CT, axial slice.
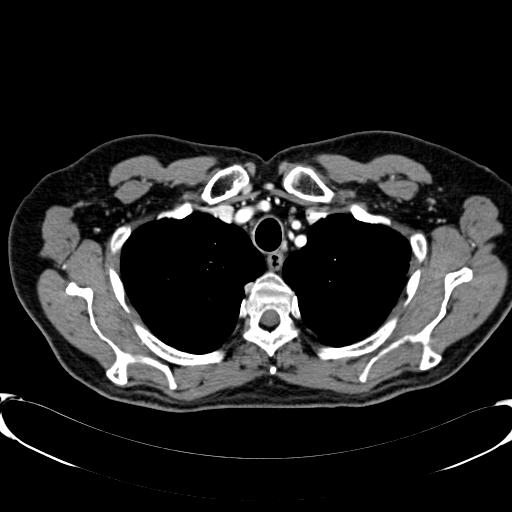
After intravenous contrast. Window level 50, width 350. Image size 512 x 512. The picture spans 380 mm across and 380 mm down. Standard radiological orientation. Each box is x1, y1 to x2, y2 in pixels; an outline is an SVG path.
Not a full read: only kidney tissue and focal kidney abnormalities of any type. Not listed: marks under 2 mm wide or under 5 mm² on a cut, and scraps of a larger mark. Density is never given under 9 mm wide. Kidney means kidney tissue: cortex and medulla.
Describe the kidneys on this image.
The slice lies above the level of the kidneys, by roughly 27 cm; no kidney tissue is cut.